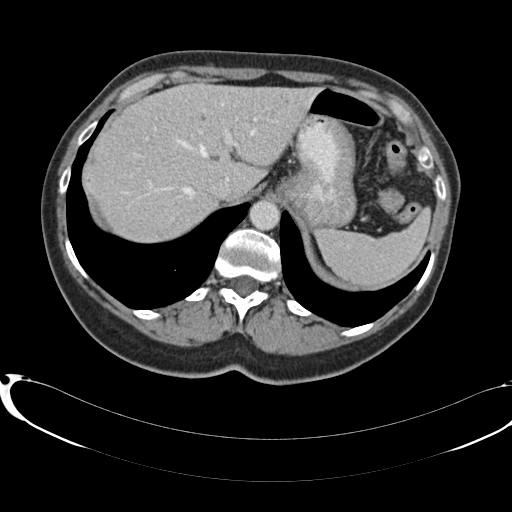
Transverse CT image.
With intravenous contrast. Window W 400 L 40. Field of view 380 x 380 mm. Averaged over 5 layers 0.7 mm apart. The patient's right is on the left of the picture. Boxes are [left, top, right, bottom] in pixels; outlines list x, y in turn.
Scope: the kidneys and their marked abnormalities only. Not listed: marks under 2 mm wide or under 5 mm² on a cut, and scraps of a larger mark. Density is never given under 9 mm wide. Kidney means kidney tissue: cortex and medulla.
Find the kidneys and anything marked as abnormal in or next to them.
This slice is roughly 3 cm above the level of the kidneys and shows no kidney.